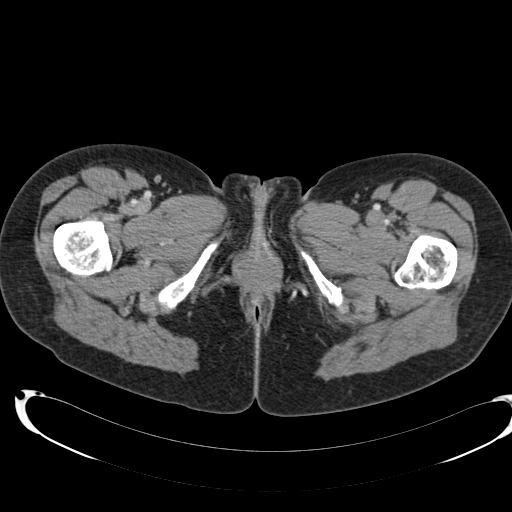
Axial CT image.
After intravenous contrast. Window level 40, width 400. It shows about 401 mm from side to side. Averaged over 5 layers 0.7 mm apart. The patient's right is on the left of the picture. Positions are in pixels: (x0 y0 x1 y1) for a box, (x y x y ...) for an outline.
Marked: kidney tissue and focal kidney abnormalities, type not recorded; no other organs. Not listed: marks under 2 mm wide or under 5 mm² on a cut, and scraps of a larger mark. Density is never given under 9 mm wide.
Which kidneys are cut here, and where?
This slice is roughly 20 cm below the level of the kidneys and shows no kidney.
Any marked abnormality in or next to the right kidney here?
No.
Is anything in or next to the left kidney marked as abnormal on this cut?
No.